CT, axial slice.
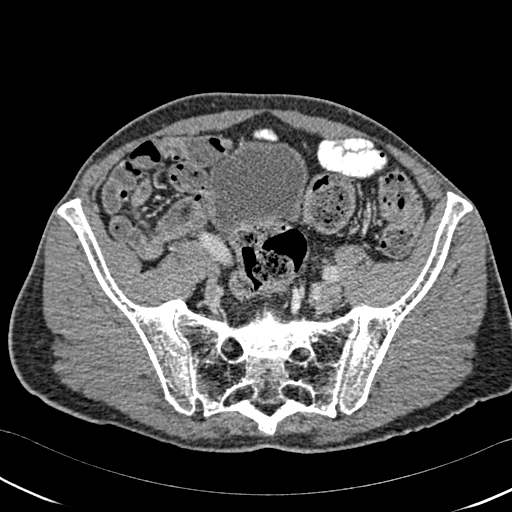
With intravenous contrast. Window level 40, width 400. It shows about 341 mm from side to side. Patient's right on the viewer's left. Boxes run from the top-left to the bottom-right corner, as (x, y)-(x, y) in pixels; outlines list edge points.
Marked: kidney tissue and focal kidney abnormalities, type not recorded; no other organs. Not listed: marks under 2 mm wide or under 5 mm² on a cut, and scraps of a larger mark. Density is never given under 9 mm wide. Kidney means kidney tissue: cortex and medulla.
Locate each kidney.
The slice lies below the level of the kidneys, by roughly 10 cm; no kidney tissue is cut.
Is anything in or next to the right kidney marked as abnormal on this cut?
No.
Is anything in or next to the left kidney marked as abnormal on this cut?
No.